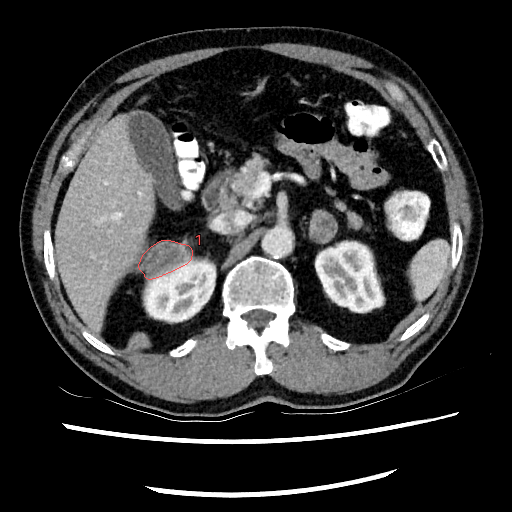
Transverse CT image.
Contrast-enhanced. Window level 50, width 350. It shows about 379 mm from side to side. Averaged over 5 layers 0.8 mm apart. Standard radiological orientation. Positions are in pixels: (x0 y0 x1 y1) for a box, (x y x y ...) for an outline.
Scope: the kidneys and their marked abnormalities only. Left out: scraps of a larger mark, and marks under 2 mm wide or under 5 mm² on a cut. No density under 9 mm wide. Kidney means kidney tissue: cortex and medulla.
Right kidney tissue: outline (192 260 202 260 208 262 215 269 213 290 206 304 194 316 180 322 171 323 166 320 160 320 152 317 147 312 144 303 144 294 147 284 154 277 175 268 178 268). Left kidney tissue: outline (346 240 353 240 354 242 362 243 363 245 369 247 372 250 374 257 374 265 376 266 377 275 380 278 382 292 384 293 385 301 382 307 375 308 372 311 365 313 353 312 350 311 348 308 340 307 327 296 326 291 323 288 322 282 320 281 316 272 315 261 317 254 320 251 327 249 328 247 333 247 340 242 345 242), cut through its upper pole.
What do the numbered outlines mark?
1. 4.0 x 2.3 cm mass next to the right kidney, probably arising from the adrenal gland; about 50 HU inside, darker than the nearby kidney tissue (about 175 HU).